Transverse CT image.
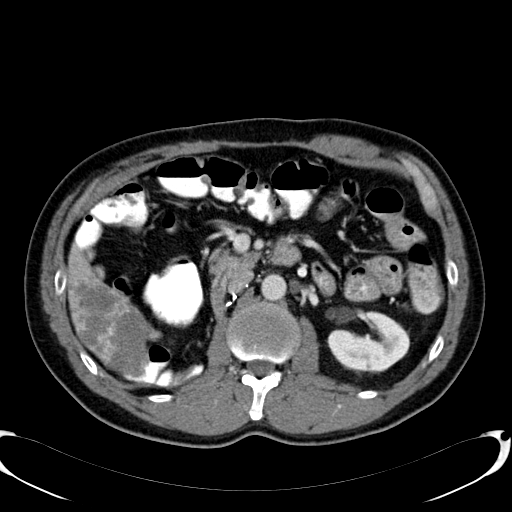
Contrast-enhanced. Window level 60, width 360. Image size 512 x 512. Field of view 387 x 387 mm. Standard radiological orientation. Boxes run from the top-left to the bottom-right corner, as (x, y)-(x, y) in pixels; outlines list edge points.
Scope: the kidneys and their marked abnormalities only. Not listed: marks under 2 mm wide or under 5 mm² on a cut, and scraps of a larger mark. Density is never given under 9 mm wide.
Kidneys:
The right kidney is absent. Left kidney tissue: (326, 310)-(412, 374).
Left renal focal abnormality, at (366, 362)-(371, 368); under 5 mm on this cut.